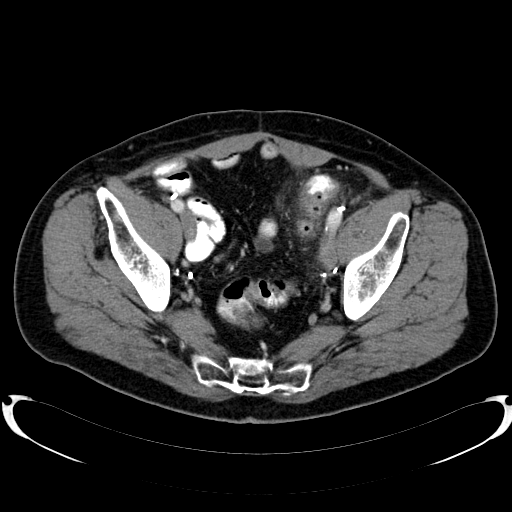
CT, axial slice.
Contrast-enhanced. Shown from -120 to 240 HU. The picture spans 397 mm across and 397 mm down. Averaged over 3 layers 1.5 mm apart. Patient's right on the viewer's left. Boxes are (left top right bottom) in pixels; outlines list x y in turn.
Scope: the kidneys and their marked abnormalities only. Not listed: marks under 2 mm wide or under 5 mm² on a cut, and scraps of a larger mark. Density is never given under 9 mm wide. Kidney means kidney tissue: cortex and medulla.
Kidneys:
This slice is roughly 12 cm below the level of the kidneys and shows no kidney.